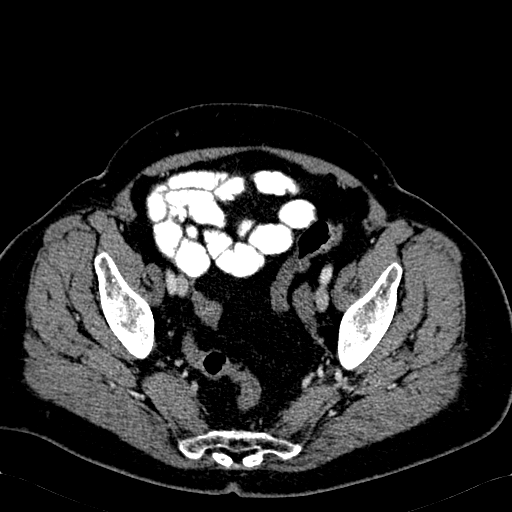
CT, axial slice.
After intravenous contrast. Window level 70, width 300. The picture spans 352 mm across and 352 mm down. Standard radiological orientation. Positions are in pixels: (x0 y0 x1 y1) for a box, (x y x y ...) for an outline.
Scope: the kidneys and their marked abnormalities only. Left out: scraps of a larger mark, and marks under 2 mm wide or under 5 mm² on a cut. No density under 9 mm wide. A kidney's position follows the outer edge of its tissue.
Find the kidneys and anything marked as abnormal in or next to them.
No kidney is on this slice, which lies roughly 12 cm below the level of the kidney.